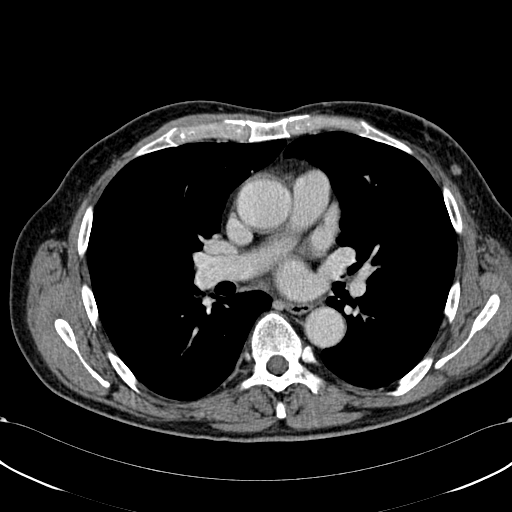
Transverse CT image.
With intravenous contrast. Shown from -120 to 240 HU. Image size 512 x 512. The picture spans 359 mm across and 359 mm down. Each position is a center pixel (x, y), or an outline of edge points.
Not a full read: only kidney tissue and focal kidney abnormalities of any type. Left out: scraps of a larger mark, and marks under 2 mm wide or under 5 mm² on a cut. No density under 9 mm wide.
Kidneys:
The slice lies above the level of the kidneys, by roughly 16 cm; no kidney tissue is cut.